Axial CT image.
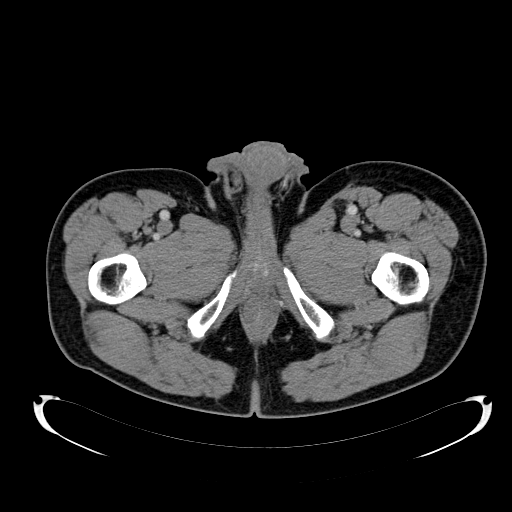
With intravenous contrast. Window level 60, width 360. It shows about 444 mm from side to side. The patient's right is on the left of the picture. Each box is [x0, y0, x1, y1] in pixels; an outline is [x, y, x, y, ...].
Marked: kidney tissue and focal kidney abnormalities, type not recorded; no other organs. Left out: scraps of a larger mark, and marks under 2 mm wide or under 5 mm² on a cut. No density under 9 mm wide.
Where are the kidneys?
This slice is about 23 cm below the level of the kidneys and shows no kidney.
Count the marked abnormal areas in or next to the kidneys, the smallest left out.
None.